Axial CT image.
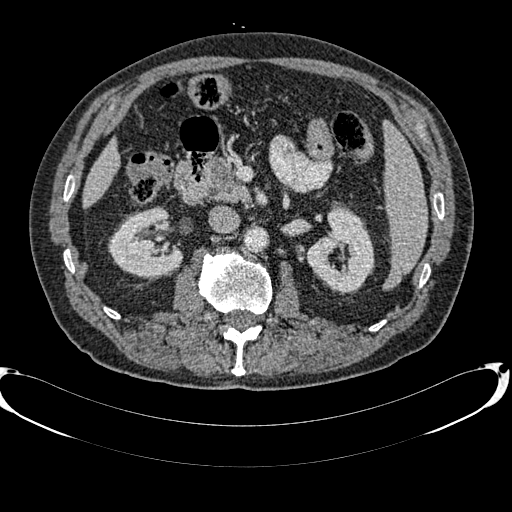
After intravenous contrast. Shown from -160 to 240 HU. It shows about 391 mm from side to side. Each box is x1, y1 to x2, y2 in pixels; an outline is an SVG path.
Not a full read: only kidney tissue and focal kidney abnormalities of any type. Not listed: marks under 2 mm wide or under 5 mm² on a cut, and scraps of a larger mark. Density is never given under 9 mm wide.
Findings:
Right kidney x1=108 y1=206 x2=184 y2=281, at the level of its middle third. Left kidney x1=305 y1=205 x2=375 y2=295.
No focal abnormality is recorded in either kidney on this cut.